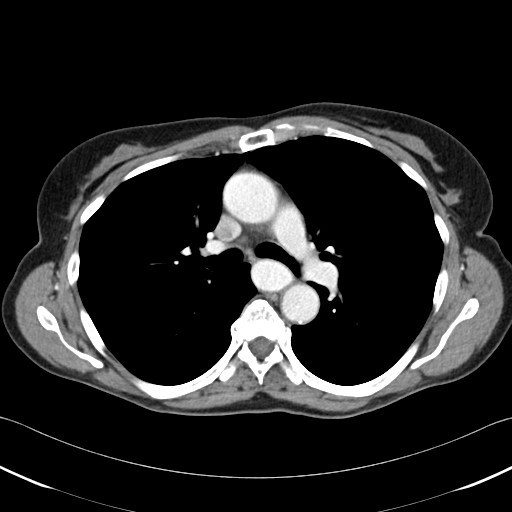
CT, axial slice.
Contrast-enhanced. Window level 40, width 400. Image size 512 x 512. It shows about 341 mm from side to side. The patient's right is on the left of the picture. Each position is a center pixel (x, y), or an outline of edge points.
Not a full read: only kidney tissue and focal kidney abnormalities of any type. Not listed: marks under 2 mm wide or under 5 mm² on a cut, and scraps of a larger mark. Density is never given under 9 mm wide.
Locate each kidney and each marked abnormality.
No kidney is on this slice, which lies about 13 cm above the level of the kidneys.